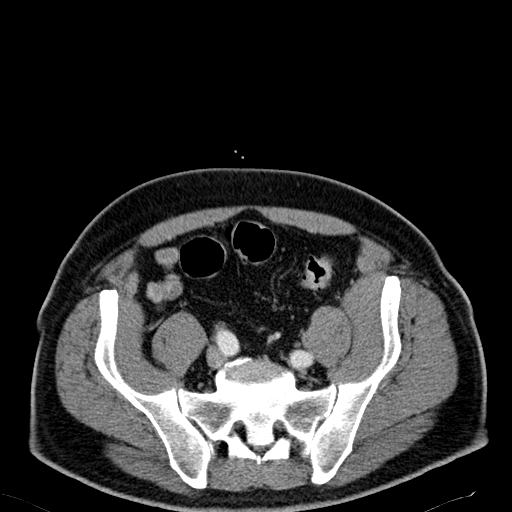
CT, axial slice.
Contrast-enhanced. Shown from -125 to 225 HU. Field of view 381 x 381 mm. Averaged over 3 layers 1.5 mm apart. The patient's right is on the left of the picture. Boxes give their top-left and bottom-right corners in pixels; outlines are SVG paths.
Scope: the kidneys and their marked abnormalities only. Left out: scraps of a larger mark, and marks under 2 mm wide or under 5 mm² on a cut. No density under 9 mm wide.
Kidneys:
The slice lies below the level of the kidneys, by about 10 cm; no kidney tissue is cut.